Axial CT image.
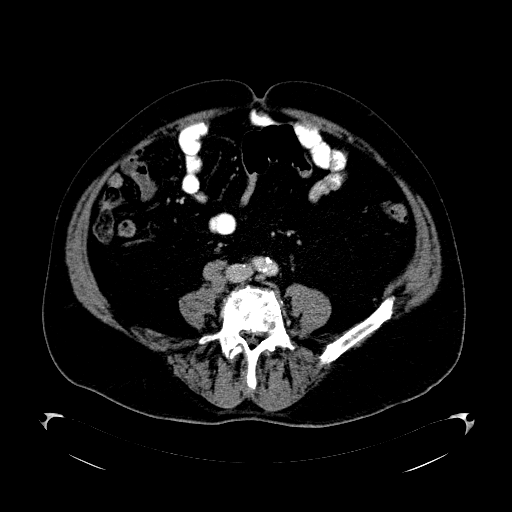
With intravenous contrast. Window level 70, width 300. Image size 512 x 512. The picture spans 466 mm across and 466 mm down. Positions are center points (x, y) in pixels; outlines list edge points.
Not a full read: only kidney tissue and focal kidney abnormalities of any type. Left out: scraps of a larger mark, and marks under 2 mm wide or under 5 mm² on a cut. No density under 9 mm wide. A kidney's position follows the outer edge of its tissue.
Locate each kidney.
No kidney is on this slice, which lies roughly 5 cm below the level of the kidneys.
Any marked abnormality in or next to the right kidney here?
No.
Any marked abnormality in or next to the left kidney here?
No.